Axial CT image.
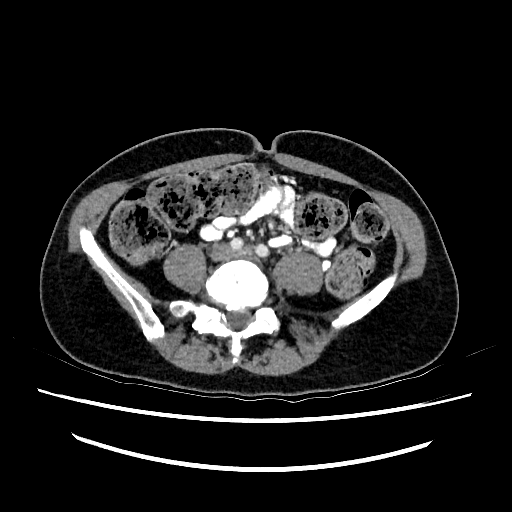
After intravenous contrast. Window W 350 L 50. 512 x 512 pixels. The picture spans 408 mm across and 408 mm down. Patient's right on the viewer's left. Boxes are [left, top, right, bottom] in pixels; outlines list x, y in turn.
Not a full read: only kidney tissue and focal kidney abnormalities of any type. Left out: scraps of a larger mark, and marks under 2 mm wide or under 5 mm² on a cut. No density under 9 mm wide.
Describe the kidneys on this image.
This slice is roughly 4 cm below the level of the kidneys and shows no kidney.